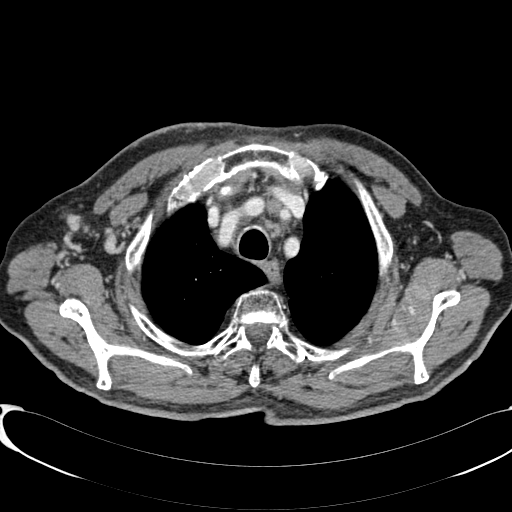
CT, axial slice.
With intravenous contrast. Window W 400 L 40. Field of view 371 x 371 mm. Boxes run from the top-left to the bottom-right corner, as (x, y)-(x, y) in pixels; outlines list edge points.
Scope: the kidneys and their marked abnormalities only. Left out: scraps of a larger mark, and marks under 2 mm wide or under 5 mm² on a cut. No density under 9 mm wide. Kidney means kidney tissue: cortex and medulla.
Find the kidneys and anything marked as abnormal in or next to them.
No kidney is on this slice, which lies roughly 21 cm above the level of the kidneys.